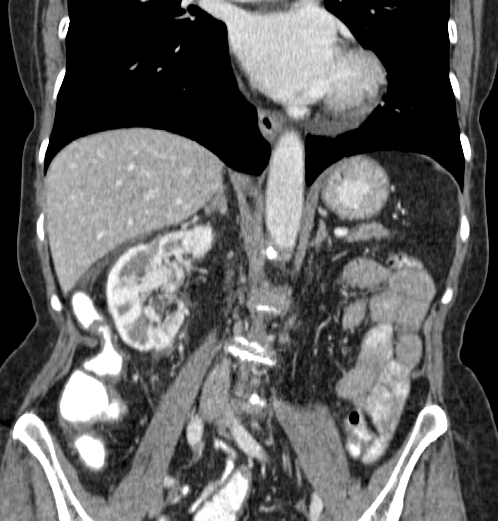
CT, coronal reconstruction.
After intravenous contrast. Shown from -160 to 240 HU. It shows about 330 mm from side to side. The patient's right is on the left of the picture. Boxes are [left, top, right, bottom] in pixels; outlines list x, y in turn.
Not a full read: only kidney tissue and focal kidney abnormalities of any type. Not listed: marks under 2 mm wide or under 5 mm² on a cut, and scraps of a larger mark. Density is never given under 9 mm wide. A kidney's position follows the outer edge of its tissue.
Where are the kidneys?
Right kidney [105, 224, 216, 355]. The left renal fossa holds no kidney.
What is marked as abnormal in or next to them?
The right kidney shows no marked lesion here.